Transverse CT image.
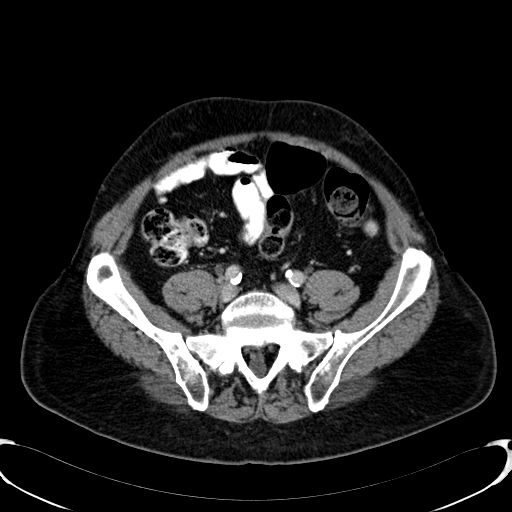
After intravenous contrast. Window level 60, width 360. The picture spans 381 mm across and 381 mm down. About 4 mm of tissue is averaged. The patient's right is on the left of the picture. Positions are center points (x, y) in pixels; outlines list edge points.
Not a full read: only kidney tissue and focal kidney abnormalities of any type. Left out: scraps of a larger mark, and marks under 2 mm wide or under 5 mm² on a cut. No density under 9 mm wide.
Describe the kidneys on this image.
No kidney is on this slice, which lies about 7 cm below the level of the kidneys.